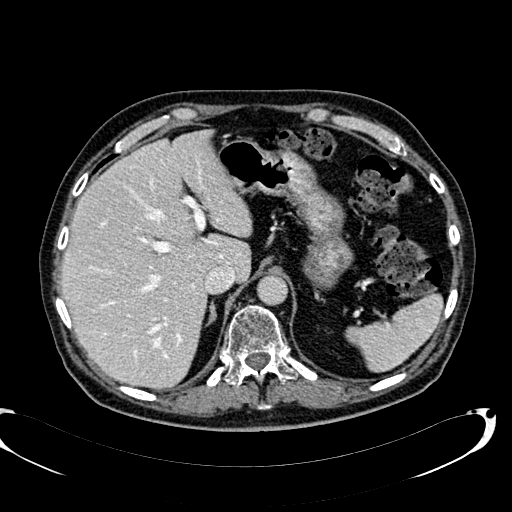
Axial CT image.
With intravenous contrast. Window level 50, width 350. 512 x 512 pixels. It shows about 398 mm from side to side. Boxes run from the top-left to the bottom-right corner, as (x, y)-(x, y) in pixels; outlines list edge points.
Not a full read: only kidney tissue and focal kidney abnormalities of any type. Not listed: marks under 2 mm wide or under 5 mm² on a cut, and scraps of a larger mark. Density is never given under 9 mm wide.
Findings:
The slice lies above the level of the kidneys, by less than 3 cm; no kidney tissue is cut.